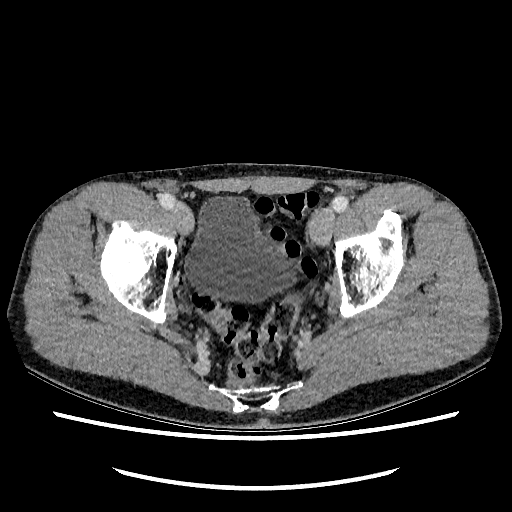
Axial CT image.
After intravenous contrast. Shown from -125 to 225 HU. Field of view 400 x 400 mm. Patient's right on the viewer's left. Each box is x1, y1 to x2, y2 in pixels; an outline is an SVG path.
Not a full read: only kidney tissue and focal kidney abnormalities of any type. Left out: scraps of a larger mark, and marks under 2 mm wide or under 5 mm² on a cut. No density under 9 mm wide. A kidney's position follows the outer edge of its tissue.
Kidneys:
This slice is about 17 cm below the level of the kidneys and shows no kidney.